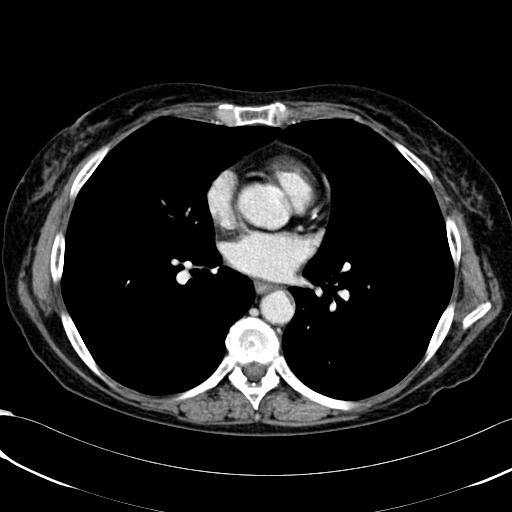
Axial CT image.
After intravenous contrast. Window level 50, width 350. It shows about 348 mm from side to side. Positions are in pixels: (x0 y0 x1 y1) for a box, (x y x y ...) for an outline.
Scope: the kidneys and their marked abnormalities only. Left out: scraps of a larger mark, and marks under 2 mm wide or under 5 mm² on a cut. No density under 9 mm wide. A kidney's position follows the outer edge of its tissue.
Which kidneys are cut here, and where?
No kidney is on this slice, which lies roughly 12 cm above the level of the kidneys.
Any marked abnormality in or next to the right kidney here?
No.
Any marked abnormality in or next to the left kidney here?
No.